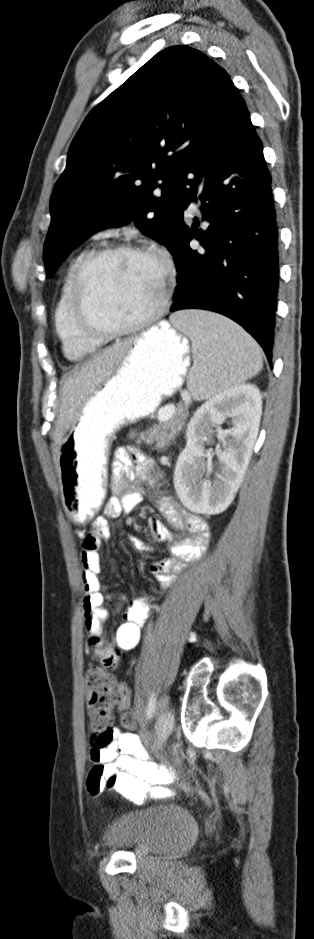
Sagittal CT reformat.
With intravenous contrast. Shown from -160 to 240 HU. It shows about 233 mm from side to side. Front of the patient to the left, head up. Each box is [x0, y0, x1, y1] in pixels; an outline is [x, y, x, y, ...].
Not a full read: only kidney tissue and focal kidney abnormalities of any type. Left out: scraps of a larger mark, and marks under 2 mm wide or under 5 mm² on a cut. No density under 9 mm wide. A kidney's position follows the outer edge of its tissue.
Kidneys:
The left renal parenchyma is at [171, 381, 265, 517].
The left kidney shows no marked lesion here.